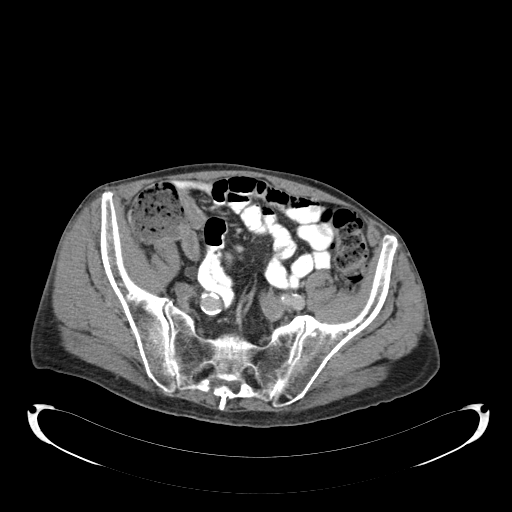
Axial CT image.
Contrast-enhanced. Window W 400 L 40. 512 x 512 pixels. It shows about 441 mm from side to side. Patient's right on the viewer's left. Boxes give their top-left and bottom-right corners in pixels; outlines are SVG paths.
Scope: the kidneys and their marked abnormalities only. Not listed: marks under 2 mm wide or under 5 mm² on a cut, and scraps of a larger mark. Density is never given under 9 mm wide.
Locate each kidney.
This slice is about 5 cm below the level of the kidneys and shows no kidney.
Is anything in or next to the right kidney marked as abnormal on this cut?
No.
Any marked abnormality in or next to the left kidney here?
No.